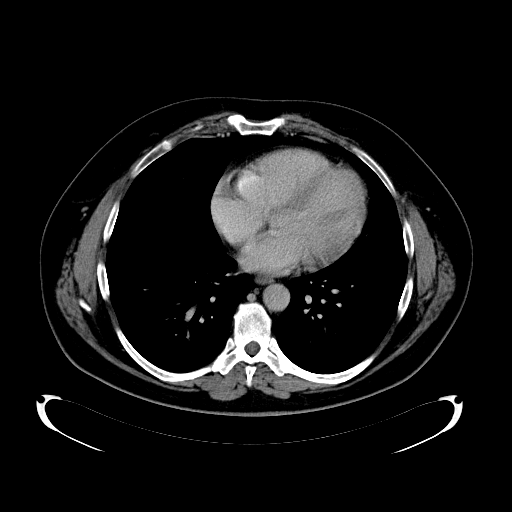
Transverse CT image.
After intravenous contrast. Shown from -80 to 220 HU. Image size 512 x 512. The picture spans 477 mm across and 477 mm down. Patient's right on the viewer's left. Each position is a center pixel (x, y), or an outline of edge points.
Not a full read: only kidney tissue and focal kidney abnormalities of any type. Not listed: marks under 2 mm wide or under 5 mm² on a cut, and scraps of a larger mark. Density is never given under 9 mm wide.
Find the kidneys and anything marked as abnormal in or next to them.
The slice lies above the level of the kidneys, by roughly 11 cm; no kidney tissue is cut.